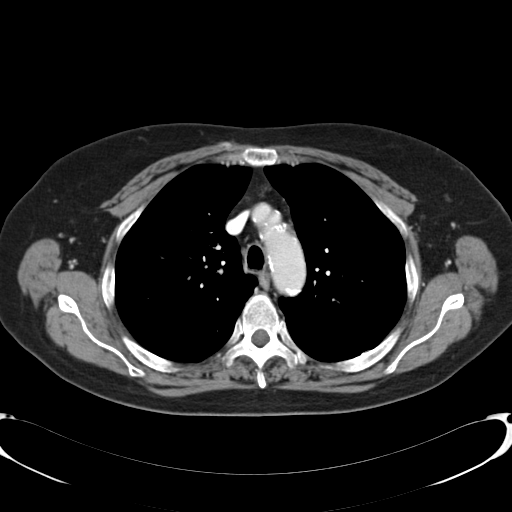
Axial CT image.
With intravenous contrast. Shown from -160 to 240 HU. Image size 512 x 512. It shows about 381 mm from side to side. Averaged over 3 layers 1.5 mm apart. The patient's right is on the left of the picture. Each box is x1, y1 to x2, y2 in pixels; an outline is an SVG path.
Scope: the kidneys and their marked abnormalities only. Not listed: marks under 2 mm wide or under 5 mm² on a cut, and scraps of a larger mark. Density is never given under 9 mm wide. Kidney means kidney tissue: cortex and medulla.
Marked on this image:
No kidney is on this slice, which lies about 19 cm above the level of the kidney.